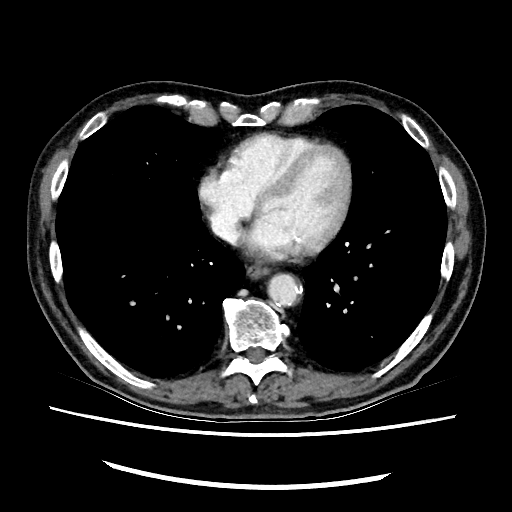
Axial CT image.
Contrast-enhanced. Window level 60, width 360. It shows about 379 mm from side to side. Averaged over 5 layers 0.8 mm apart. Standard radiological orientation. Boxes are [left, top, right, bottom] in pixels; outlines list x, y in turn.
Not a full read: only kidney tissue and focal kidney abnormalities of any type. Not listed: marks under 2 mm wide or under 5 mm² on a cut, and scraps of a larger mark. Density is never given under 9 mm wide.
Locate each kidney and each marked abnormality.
The slice lies above the level of the kidneys, by roughly 9 cm; no kidney tissue is cut.